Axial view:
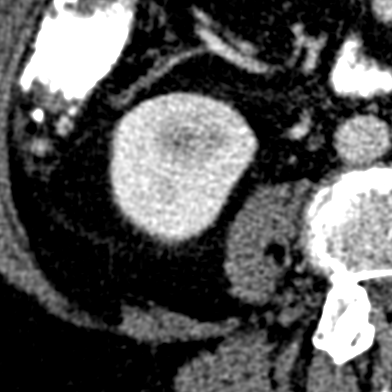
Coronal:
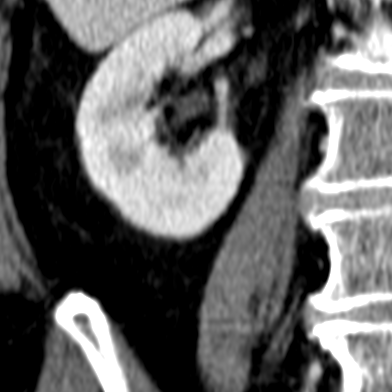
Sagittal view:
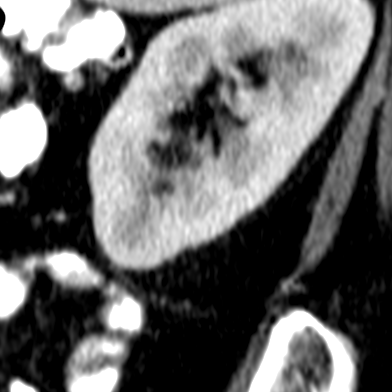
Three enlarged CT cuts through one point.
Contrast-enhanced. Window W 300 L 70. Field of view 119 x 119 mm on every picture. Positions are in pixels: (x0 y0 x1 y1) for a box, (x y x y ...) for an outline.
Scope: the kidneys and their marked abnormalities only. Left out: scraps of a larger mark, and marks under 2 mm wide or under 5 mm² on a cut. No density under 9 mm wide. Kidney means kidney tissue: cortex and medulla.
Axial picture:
The right renal parenchyma is at (112 90 258 246); the slice crosses its lower pole.
The right kidney shows no marked lesion here.
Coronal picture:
Right kidney (73 8 248 241).
The right kidney shows no marked lesion here.
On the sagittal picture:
The right renal parenchyma is at (86 0 379 274).
The right kidney shows no marked lesion here.